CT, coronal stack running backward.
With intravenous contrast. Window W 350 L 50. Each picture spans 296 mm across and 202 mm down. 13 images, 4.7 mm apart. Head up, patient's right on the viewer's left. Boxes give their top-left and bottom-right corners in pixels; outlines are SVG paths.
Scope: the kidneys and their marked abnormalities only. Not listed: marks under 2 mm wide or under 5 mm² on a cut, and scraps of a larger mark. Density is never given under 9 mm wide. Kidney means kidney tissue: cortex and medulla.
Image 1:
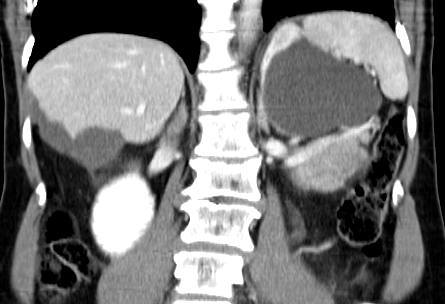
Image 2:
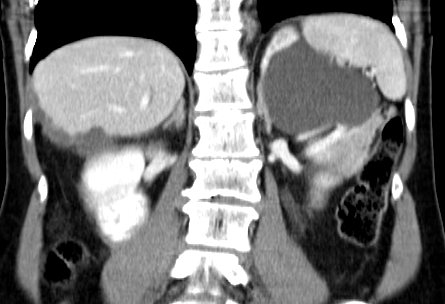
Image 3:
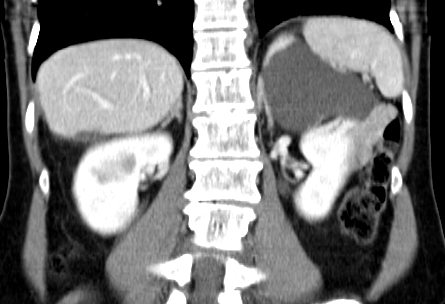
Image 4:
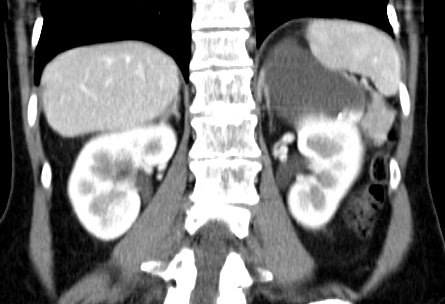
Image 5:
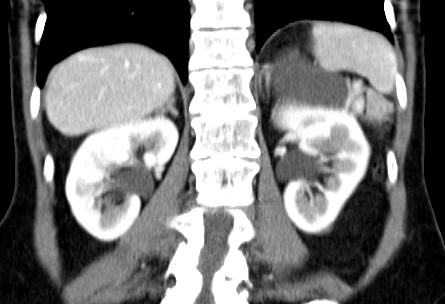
The right kidney comes into view on image 2. The left kidney comes into view on image 3. On image 3, right kidney x1=74 y1=132 x2=173 y2=236 and left kidney x1=293 y1=130 x2=353 y2=222. Images 1 to 5: no focal lesion recorded.
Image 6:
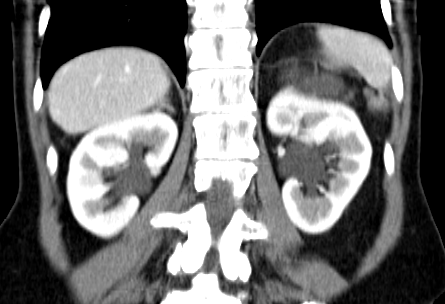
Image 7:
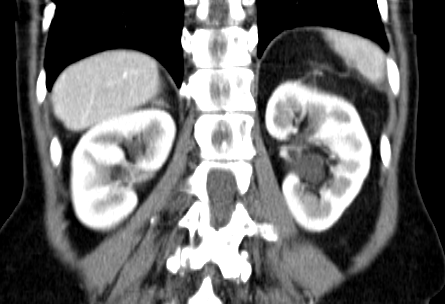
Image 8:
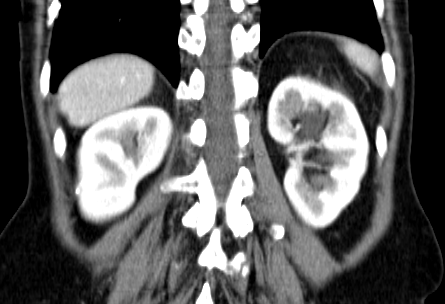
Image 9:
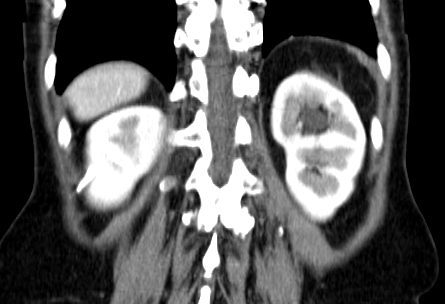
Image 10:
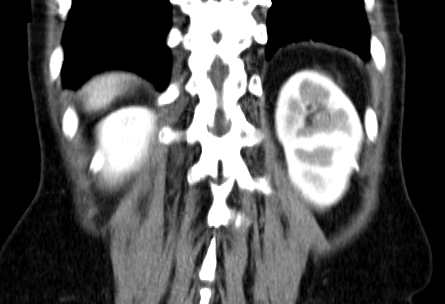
On image 10, right kidney x1=96 y1=105 x2=154 y2=184 and left kidney x1=274 y1=68 x2=363 y2=209. Images 6 to 10: no focal lesion recorded.
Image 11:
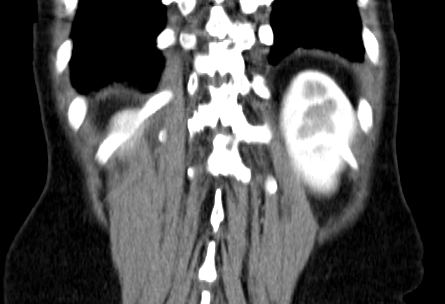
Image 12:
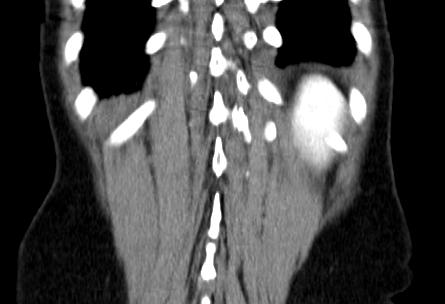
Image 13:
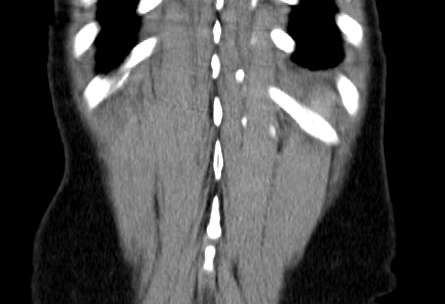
Image 12: left kidney x1=291 y1=74 x2=346 y2=160. Images 11 to 13: no focal lesion recorded. Right kidney: last seen on image 11. Left kidney: last seen on image 12.
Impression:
Right kidney: about 10 cm long, about 110 mL of kidney tissue, no marked focal lesions.
Left kidney: about 11 cm long, about 140 mL of kidney tissue, no marked focal lesions.